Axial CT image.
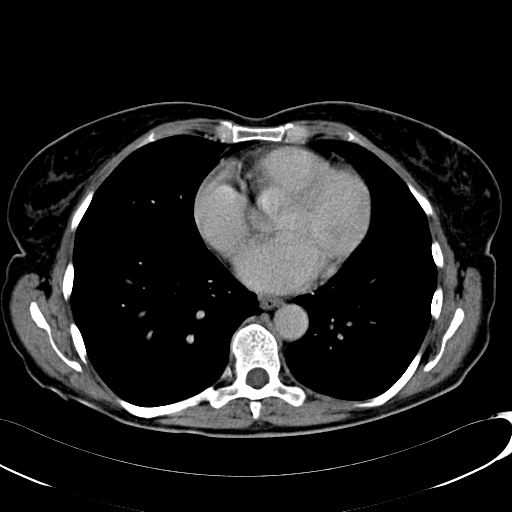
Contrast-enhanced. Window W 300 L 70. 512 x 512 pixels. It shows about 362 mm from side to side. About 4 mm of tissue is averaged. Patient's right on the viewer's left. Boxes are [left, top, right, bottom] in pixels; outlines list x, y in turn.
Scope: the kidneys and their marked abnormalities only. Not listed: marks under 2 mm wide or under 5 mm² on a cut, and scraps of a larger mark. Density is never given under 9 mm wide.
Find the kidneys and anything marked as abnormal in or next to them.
The slice lies above the level of the kidneys, by about 7 cm; no kidney tissue is cut.